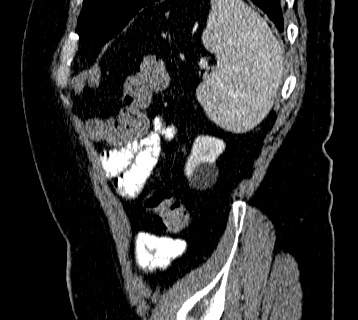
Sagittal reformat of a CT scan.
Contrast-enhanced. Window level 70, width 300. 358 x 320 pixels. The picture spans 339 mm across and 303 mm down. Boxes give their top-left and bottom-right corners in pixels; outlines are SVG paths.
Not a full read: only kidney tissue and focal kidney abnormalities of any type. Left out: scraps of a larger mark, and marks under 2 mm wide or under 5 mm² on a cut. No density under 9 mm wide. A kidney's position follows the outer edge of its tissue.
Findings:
Left kidney tissue: outline M200 136H210L212 138L220 139L223 141L225 147L222 154L217 159L216 164L201 162L195 166L192 175L188 177L186 174V165L188 162V158L191 154L194 141L196 140V138H198Z.
- The left kidney has a focal lesion of 31 x 27 mm, lower third, at x1=186 y1=161 x2=219 y2=191; attenuation near 10 HU, darker than the nearby kidney tissue (about 135 HU).